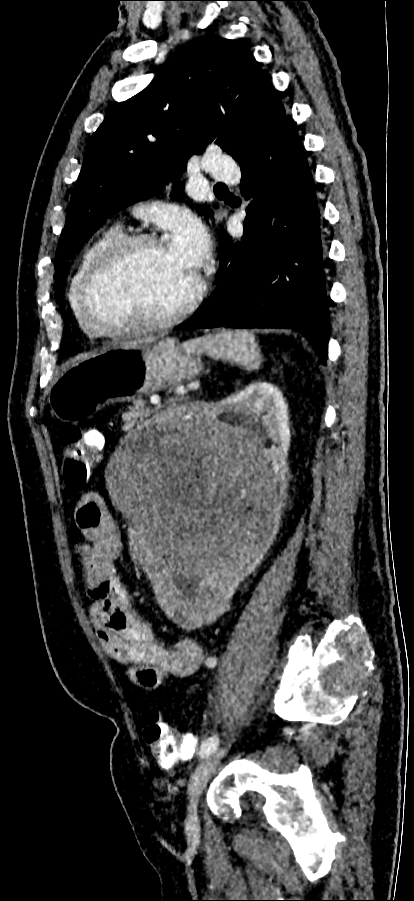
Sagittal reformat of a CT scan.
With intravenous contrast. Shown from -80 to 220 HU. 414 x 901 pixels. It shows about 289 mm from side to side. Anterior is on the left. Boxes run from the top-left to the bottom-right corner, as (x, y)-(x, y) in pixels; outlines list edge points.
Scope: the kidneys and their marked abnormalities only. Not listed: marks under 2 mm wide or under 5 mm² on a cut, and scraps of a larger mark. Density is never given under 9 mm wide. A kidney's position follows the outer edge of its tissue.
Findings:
Left kidney tissue: outline (256, 381) (266, 381) (268, 383) (275, 385) (283, 393) (285, 397) (289, 411) (289, 424) (291, 429) (288, 463) (284, 463) (282, 458) (265, 453) (264, 449) (266, 447) (262, 444) (261, 440) (252, 437) (256, 434) (255, 432) (215, 421) (215, 414) (210, 401) (216, 401) (234, 395) (249, 384) (254, 383).
[{"finding": "lesion", "kidney": "left", "size": "159 by 126 mm", "density": "mean about 55 HU", "location": "outline (192, 401) (205, 401) (209, 402) (214, 406) (213, 409) (215, 412) (215, 419) (220, 423) (226, 423) (228, 425) (233, 425) (251, 431) (255, 431) (256, 435) (252, 437) (254, 438) (261, 439) (261, 441) (266, 446) (264, 451) (272, 455) (282, 457) (288, 464) (287, 481) (281, 511) (279, 531) (273, 547) (262, 562) (248, 573) (240, 582) (232, 600) (229, 603) (229, 607) (223, 613) (221, 613) (215, 620) (208, 624) (197, 628) (186, 629) (171, 620) (159, 607) (155, 589) (151, 584) (146, 573) (135, 562) (132, 557) (129, 548) (130, 531) (126, 525) (125, 519) (114, 506) (110, 493) (105, 484) (105, 476) (111, 459) (116, 453) (117, 446) (119, 446) (122, 443) (126, 433) (126, 429) (132, 429) (136, 424) (142, 424) (155, 415) (164, 405) (168, 403)"}]